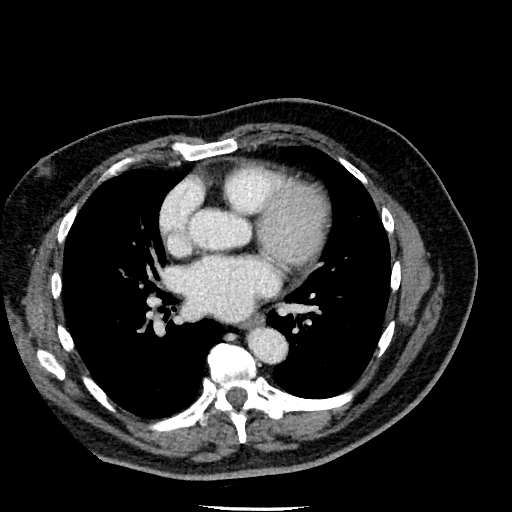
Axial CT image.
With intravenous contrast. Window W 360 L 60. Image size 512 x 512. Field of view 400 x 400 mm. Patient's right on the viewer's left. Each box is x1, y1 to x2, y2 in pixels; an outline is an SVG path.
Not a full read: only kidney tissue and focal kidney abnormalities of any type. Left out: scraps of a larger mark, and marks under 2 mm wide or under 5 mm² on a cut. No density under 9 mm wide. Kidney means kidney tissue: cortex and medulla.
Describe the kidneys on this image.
No kidney is on this slice, which lies roughly 9 cm above the level of the kidney.